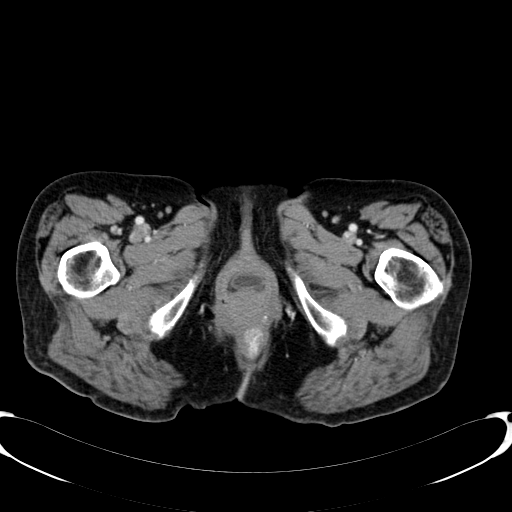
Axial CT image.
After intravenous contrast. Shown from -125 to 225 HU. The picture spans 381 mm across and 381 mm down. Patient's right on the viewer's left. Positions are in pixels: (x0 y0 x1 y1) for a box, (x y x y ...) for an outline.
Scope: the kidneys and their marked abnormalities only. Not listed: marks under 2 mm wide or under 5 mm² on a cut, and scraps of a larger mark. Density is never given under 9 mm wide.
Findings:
No kidney is on this slice, which lies about 19 cm below the level of the kidney.